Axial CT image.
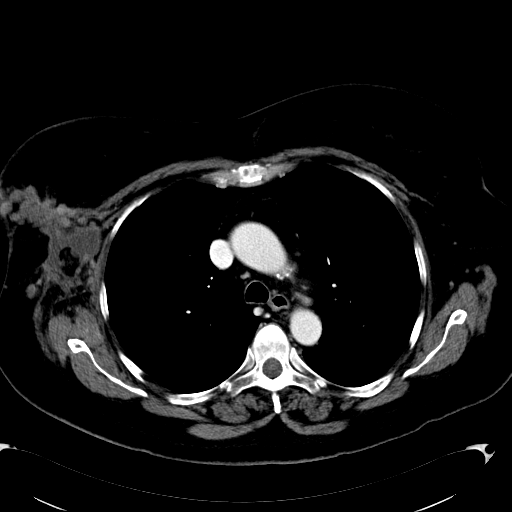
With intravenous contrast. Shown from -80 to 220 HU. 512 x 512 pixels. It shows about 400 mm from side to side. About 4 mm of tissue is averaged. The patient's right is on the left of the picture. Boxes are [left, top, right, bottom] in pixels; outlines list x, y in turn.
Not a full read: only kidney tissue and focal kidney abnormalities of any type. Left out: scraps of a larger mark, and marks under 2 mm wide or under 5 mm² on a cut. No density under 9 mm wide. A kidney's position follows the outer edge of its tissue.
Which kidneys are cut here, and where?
The slice lies above the level of the kidneys, by roughly 16 cm; no kidney tissue is cut.
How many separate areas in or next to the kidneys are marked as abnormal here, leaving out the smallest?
None.